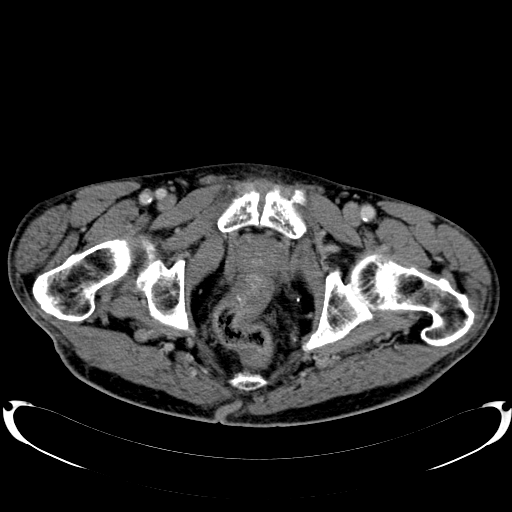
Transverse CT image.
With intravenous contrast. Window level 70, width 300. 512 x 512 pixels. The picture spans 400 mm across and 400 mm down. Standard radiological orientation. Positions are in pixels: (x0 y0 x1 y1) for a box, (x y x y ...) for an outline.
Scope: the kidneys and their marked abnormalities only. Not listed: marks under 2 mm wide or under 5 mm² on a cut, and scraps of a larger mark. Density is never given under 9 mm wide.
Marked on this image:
The slice lies below the level of the kidneys, by roughly 17 cm; no kidney tissue is cut.